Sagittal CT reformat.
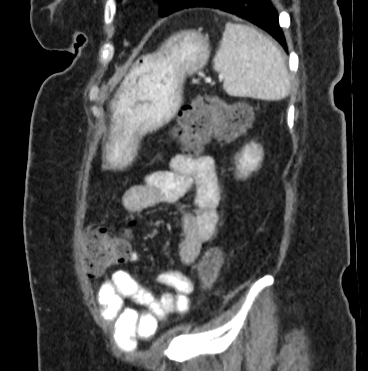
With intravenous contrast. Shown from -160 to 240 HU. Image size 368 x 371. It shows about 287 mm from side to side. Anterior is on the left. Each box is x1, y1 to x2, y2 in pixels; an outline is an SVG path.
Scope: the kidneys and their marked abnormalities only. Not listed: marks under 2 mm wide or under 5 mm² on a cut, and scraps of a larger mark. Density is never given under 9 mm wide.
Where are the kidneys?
Left kidney tissue: outline M249 144H257L262 149V161L255 171L248 175H242L239 172L238 169V160L239 157L242 154L245 146Z.
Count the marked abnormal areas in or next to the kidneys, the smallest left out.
None.
No focal abnormality is marked in the left kidney on this image.